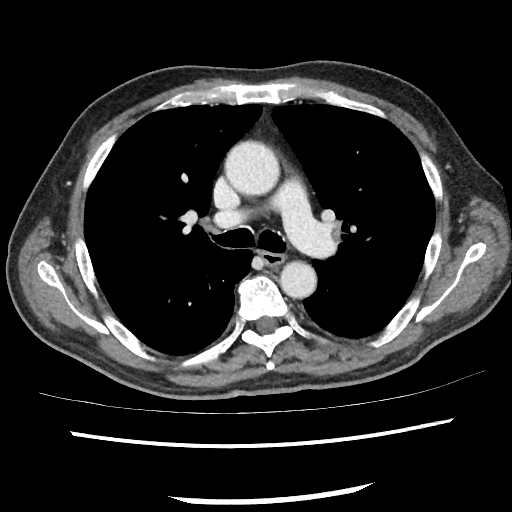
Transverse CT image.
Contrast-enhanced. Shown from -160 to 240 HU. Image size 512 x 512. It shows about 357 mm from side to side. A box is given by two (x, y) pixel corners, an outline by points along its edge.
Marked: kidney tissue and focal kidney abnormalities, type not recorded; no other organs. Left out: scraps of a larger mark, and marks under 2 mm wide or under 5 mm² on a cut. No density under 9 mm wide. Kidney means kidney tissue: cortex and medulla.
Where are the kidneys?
No kidney is on this slice, which lies about 15 cm above the level of the kidneys.
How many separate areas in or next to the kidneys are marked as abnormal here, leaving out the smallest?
None.